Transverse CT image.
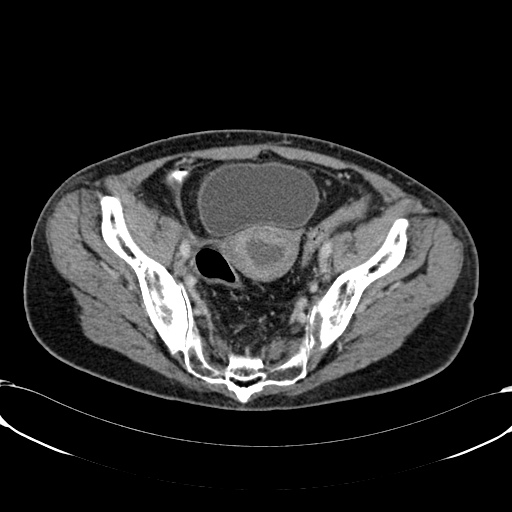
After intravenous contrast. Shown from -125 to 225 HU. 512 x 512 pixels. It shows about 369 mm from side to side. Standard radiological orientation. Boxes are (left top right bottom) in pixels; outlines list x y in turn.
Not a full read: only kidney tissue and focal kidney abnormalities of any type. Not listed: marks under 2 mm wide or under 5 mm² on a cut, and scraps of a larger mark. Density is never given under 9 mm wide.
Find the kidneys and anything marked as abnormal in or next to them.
This slice is about 10 cm below the level of the kidneys and shows no kidney.